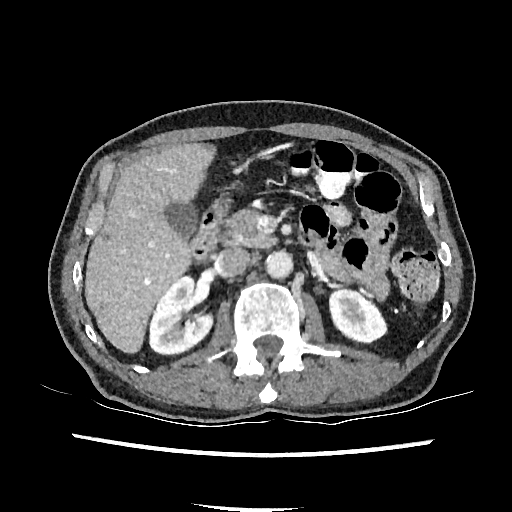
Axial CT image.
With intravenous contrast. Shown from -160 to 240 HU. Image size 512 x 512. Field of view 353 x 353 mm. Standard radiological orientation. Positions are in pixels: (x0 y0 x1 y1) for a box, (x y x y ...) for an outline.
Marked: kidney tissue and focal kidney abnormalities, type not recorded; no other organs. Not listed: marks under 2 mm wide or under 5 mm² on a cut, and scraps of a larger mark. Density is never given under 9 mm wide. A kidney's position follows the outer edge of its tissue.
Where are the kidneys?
Right kidney tissue: outline (183 277 193 278 194 290 193 297 191 299 191 309 189 306 188 308 188 312 187 310 185 308 183 310 183 312 181 313 180 324 183 326 186 324 187 321 190 321 190 324 191 321 193 321 197 315 201 315 202 313 212 313 213 323 205 338 201 339 196 345 194 345 189 350 175 355 161 355 156 351 152 350 151 348 150 325 152 318 154 317 155 309 157 308 158 302 160 301 161 297 177 280), at the level of its interpolar region. Left kidney tissue: outline (341 289 352 290 353 292 360 293 362 296 370 300 379 309 381 317 386 322 386 332 384 333 384 335 371 342 360 342 355 341 354 339 351 339 349 336 342 334 336 328 334 322 332 321 331 310 329 309 329 297 335 290); the slice crosses its lower pole.
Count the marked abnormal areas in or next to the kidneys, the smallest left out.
None.
No focal abnormality is marked in either kidney on this image.